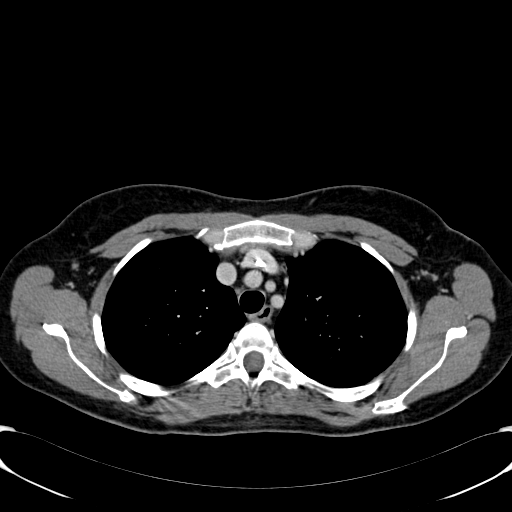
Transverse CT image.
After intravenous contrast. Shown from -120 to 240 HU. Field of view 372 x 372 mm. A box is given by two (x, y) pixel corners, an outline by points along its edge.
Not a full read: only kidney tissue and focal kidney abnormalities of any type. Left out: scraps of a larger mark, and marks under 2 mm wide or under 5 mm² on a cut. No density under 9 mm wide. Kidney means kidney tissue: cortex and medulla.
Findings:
The slice lies above the level of the kidneys, by about 17 cm; no kidney tissue is cut.